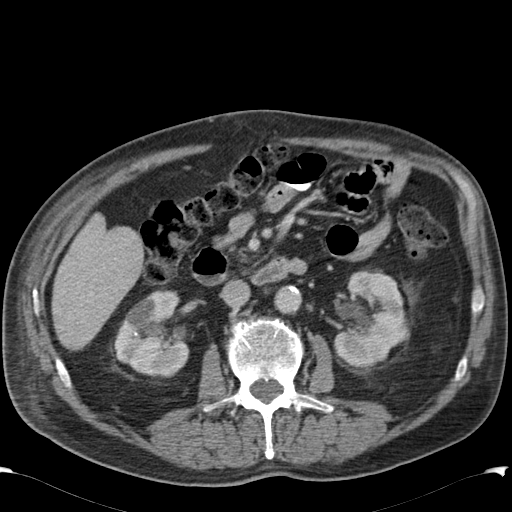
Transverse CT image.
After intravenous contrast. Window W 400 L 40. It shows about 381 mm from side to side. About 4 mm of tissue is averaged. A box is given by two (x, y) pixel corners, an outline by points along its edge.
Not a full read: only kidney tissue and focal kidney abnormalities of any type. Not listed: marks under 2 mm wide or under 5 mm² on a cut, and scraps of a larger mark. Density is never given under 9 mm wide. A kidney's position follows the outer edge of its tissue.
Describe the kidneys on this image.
Right kidney tissue: outline (165, 291) (171, 291) (175, 293) (179, 301) (173, 314) (170, 317) (165, 318) (163, 321) (158, 323) (155, 327) (155, 340) (160, 347) (170, 345) (178, 341) (183, 342) (189, 349) (189, 357) (186, 365) (172, 377) (145, 375) (132, 368) (129, 364) (122, 363) (117, 359) (115, 340) (118, 335) (120, 327) (126, 319) (133, 325) (149, 325) (151, 321) (150, 317) (155, 309) (153, 301) (148, 298) (154, 293), at the level of its interpolar region. Left kidney tissue: outline (358, 272) (379, 273) (387, 275) (395, 281) (397, 289) (403, 298) (403, 307) (406, 314) (406, 320) (409, 331) (408, 338) (404, 340) (402, 343) (392, 348) (384, 360) (375, 363) (372, 367) (367, 368) (352, 366) (346, 362) (335, 351) (334, 348) (334, 341) (340, 333) (348, 331) (358, 335) (362, 335) (366, 328) (370, 327) (375, 323) (375, 313) (381, 312) (383, 310) (382, 301) (376, 295) (370, 293) (349, 292) (350, 277).
Abnormality of the right kidney, anterior part, 24 x 18 mm, outline (149, 298) (153, 300) (153, 304) (155, 310) (150, 318) (151, 320) (150, 325) (132, 325) (129, 323) (127, 319) (127, 314) (130, 310) (141, 300); mean about 25 HU, hypodense to the adjacent parenchyma (100 HU).
Left renal abnormality, at (403, 339)-(411, 343); seen only at its margin on this cut.